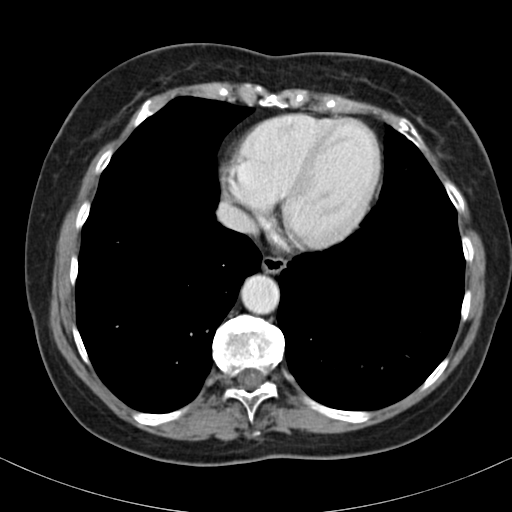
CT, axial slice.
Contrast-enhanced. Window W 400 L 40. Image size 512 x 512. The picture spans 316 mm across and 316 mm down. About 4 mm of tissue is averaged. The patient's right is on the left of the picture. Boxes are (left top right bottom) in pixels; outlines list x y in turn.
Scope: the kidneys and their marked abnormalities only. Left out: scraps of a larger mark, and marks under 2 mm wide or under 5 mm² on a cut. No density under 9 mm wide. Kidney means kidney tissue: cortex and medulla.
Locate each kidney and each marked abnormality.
This slice is less than 3 cm above the level of the kidneys and shows no kidney.